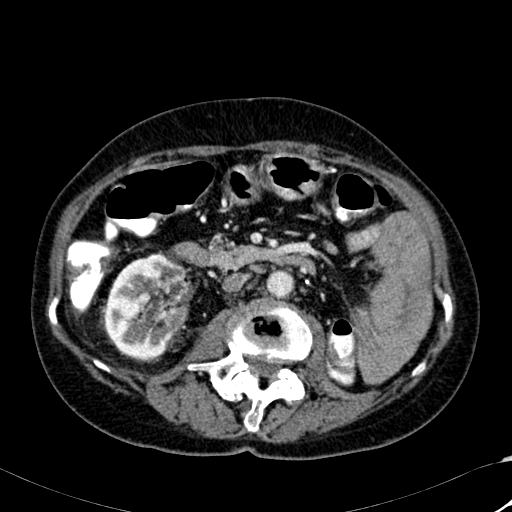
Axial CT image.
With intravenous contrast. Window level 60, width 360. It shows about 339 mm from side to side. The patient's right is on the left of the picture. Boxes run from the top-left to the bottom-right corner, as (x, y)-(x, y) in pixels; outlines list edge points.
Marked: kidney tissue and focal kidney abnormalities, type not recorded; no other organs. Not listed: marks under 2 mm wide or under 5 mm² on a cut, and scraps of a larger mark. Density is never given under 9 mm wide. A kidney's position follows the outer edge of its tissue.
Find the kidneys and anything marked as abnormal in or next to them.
Right kidney tissue: outline (154, 255) (162, 256) (182, 266) (185, 271) (186, 278) (181, 280) (178, 285) (172, 285) (172, 287) (169, 288) (173, 290) (149, 291) (148, 293) (150, 301) (147, 307) (142, 308) (144, 308) (142, 311) (143, 313) (140, 316) (140, 319) (146, 322) (149, 328) (152, 328) (154, 326) (165, 327) (167, 325) (167, 311) (169, 308) (173, 307) (185, 307) (186, 318) (181, 324) (182, 329) (180, 333) (180, 340) (178, 342) (174, 343) (169, 350) (165, 351) (160, 355) (154, 355) (145, 360) (140, 360) (133, 358) (122, 352) (113, 341) (107, 329) (106, 311) (108, 307) (110, 292) (120, 274) (131, 262). There is no left kidney.
No focal abnormality is marked in the right kidney on this image.